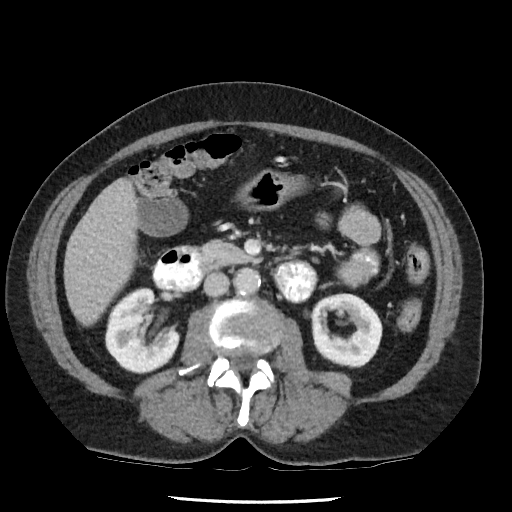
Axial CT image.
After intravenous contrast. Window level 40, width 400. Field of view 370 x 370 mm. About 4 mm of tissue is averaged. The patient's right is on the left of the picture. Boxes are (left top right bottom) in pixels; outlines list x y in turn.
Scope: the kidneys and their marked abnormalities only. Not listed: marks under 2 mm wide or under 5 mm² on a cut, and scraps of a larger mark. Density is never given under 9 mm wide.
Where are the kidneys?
Right kidney (104 287 180 374); the slice crosses its mid portion. Left kidney tissue: (311 292 384 367).
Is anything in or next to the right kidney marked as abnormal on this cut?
No. The right kidney shows no marked focal lesion here.
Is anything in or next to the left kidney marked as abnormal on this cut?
No. The left kidney shows no marked focal lesion here.